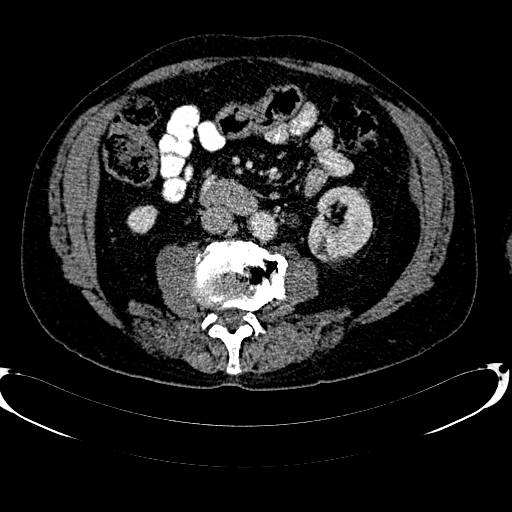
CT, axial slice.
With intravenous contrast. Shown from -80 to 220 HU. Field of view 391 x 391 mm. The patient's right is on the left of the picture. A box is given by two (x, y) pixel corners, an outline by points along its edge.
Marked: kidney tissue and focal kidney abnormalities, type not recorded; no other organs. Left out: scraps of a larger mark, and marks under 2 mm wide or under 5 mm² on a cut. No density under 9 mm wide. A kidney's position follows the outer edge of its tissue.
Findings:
Right kidney tissue: (126, 204)-(159, 235), cut through its lower pole. Left kidney tissue: outline (337, 187) (350, 187) (359, 192) (367, 200) (372, 213) (372, 234) (369, 240) (355, 254) (340, 261) (337, 261) (337, 258) (340, 255) (342, 249) (342, 241) (339, 237) (340, 235) (337, 231) (340, 231) (345, 226) (347, 209) (341, 204) (334, 204) (333, 206) (328, 208) (328, 210) (322, 212) (325, 212) (323, 215) (323, 217) (329, 228) (318, 227) (310, 231) (314, 220) (320, 214) (318, 202) (327, 191).
Focal abnormality of the left kidney, posteromedial part, 3.0 x 2.6 cm, at (307, 226)-(343, 263); mean about 95 HU, lower than the kidney tissue beside it (about 120 HU).
No focal abnormality is recorded in the right kidney on this cut.